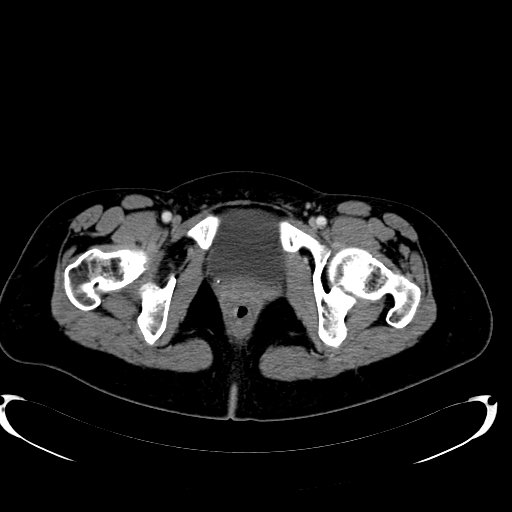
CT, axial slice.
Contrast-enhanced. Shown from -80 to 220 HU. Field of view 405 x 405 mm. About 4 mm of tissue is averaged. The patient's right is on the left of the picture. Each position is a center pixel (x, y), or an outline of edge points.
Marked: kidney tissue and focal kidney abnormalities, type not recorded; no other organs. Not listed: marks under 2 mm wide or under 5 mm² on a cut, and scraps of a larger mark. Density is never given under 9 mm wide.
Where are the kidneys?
This slice is about 19 cm below the level of the kidney and shows no kidney.
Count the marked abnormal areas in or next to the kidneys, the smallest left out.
None.